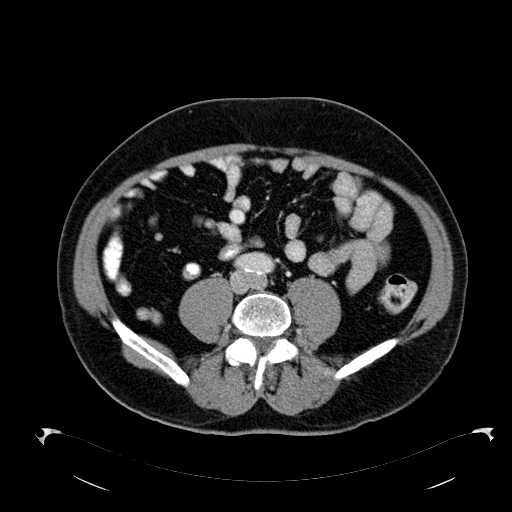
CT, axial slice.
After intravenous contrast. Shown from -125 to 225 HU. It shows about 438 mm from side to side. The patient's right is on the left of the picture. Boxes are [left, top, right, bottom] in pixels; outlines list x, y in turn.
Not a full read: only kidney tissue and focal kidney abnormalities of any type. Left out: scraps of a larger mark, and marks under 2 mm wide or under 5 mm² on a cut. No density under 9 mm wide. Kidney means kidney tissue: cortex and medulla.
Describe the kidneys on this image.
No kidney is on this slice, which lies less than 3 cm below the level of the kidneys.